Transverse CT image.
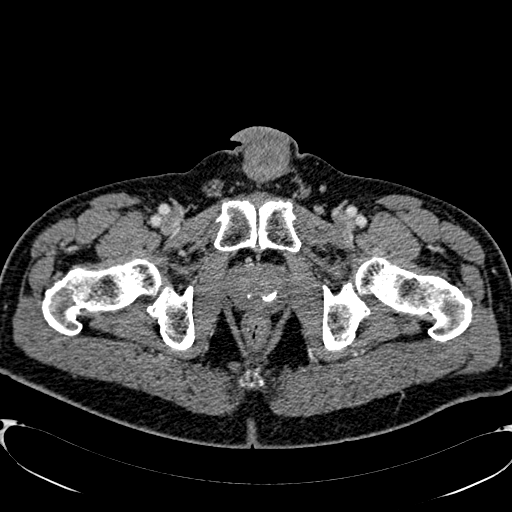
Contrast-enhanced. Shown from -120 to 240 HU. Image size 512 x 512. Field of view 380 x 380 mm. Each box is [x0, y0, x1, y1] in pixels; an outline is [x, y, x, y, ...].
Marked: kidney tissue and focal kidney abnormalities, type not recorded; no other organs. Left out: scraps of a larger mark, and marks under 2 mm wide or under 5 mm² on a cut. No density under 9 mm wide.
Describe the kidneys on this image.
This slice is about 20 cm below the level of the kidney and shows no kidney.